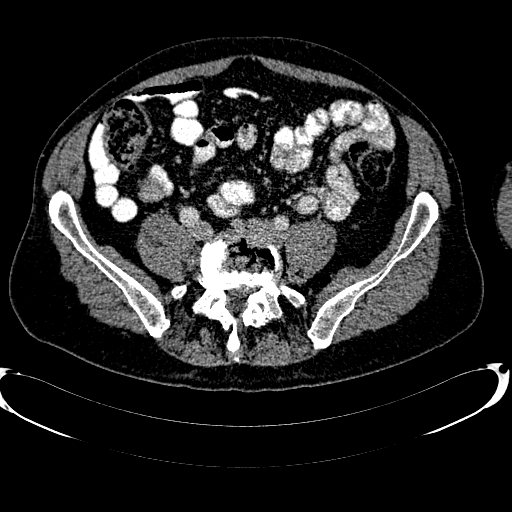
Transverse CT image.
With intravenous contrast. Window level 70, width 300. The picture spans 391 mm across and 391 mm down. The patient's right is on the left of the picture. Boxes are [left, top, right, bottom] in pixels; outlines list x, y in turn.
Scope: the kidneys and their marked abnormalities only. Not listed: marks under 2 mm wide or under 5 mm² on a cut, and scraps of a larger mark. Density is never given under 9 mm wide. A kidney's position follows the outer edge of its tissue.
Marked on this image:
This slice is about 4 cm below the level of the kidneys and shows no kidney.